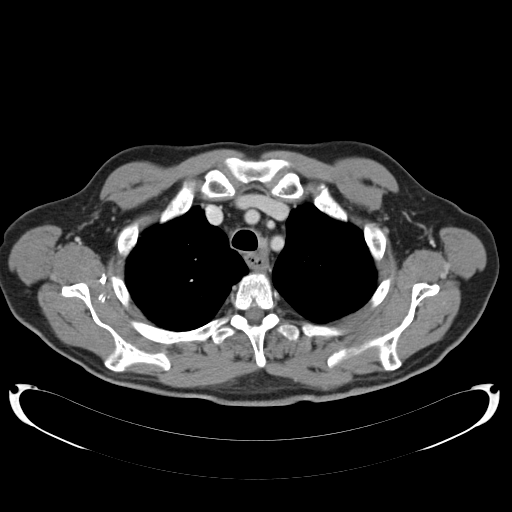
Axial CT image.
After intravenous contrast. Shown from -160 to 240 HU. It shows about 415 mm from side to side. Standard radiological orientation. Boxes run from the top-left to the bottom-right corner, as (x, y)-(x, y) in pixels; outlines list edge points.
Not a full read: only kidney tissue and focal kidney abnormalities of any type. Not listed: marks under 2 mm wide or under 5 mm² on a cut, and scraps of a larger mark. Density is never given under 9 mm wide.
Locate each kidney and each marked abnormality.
No kidney is on this slice, which lies about 21 cm above the level of the kidneys.